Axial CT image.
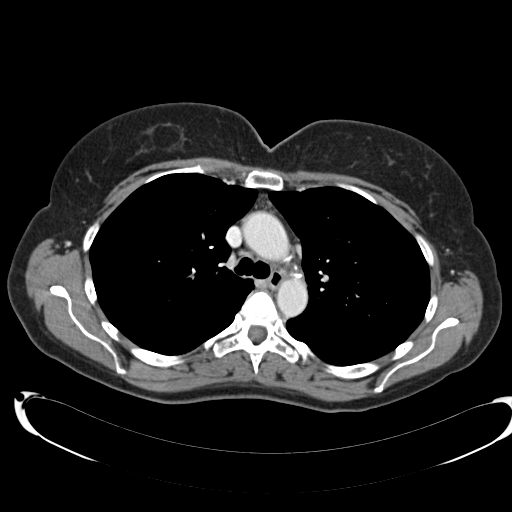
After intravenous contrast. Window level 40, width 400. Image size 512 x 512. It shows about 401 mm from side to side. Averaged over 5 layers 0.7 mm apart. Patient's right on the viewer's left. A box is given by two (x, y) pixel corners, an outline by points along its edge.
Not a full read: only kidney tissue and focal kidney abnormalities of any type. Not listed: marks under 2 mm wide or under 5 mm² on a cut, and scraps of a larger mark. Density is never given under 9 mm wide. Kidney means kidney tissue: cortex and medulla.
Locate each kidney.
This slice is about 19 cm above the level of the kidneys and shows no kidney.
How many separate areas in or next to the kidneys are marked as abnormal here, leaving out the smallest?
None.